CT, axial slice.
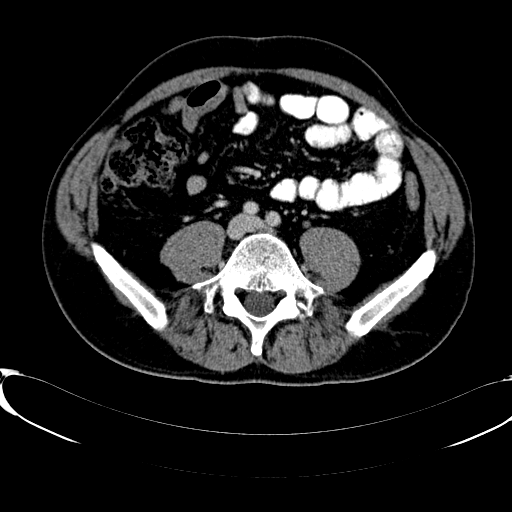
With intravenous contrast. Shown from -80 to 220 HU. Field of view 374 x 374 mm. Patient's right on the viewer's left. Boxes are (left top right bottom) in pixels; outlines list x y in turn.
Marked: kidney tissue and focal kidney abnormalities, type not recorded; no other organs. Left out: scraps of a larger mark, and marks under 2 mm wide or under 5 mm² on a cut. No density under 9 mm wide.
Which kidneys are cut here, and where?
This slice is about 5 cm below the level of the kidneys and shows no kidney.
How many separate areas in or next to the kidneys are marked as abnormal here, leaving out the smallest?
None.